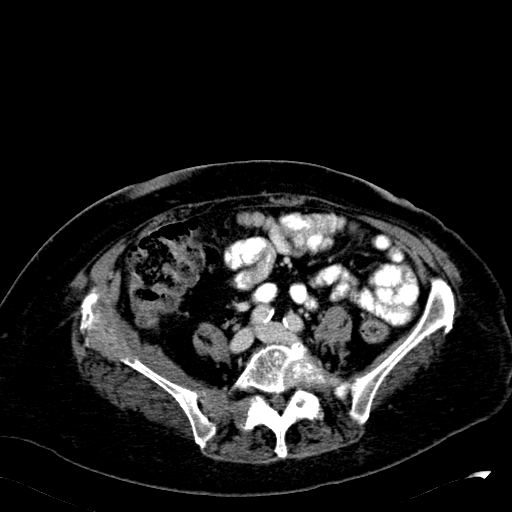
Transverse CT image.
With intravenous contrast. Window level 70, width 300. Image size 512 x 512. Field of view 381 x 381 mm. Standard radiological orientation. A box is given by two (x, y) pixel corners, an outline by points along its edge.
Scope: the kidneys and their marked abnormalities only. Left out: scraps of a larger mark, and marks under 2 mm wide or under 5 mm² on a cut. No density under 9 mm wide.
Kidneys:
This slice is roughly 3 cm below the level of the kidneys and shows no kidney.